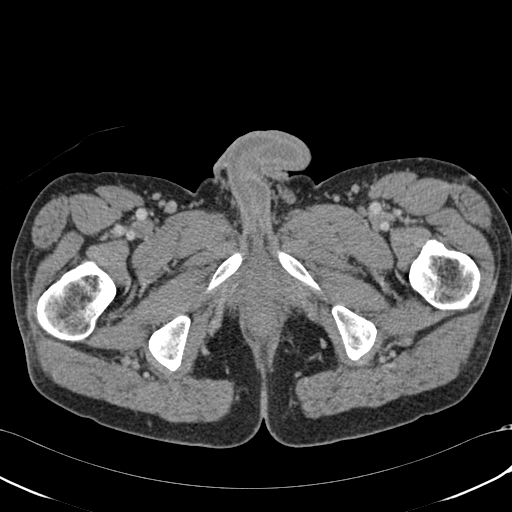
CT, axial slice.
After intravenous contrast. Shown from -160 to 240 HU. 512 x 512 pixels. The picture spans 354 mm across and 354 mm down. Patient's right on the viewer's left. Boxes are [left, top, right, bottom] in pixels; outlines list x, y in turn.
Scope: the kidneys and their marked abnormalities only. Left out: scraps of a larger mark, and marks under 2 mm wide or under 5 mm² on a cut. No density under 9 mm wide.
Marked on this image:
This slice is about 21 cm below the level of the kidneys and shows no kidney.